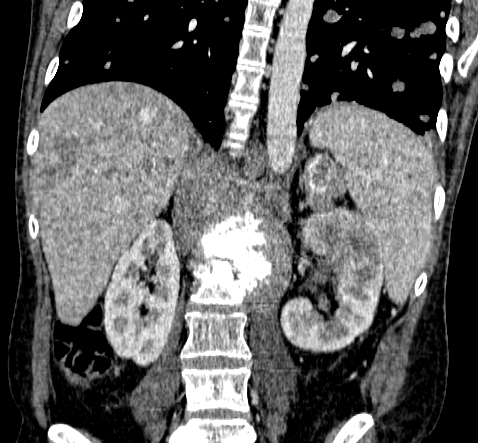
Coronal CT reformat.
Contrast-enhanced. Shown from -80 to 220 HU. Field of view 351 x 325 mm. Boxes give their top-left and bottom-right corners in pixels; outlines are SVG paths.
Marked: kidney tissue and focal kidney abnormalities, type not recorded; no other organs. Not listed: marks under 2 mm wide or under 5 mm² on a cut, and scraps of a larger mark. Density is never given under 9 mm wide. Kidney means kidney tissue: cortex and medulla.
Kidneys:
Right kidney tissue: outline M156 219H162L166 221L174 237L176 254L179 260L180 270L179 292L177 294V302L173 317L174 320L169 328L170 333L168 338L164 342L163 349L154 359V361L141 366L135 363L130 358L122 357L115 353L114 347L110 343L105 331V296L110 286L115 268L119 260L126 254L127 251L131 250V247L135 244L138 237Z. Left kidney tissue: outline M332 210H351L373 225L380 237V244L382 249V286L378 295L374 319L367 329L348 345L341 349H337L335 351H313L306 347H301L297 345L287 337L284 332L285 330L282 324V317L285 307L292 298H307L313 309L320 313L325 320L328 318L332 320L339 307L336 299L340 297L337 296L336 288L340 281L343 269L341 262L337 259H330L324 255H319L312 251L306 245V221L313 217H319Z.
No focal abnormality is marked in either kidney on this image.